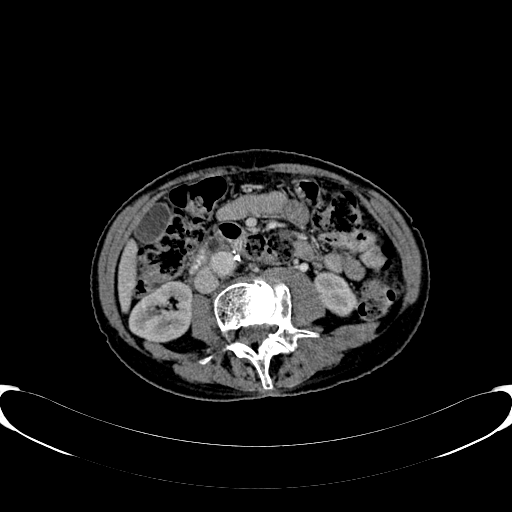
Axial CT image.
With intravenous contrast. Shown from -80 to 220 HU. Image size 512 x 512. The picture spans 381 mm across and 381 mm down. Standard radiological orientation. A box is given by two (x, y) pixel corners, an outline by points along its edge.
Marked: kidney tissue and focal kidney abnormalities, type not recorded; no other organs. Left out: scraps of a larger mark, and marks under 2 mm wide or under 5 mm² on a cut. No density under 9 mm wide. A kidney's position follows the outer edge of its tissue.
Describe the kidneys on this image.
Right kidney tissue: outline (173, 281) (180, 281) (187, 284) (192, 291) (192, 322) (187, 331) (176, 339) (163, 343) (149, 341) (134, 335) (129, 328) (129, 318) (136, 304) (148, 293) (154, 292) (163, 285). Left kidney tissue: outline (321, 273) (333, 273) (343, 277) (347, 281) (349, 287) (355, 292) (357, 303) (354, 310) (348, 316) (338, 316) (333, 314) (323, 306) (315, 290) (314, 283) (315, 278), cut through its lower pole.
No focal lesion is recorded in the left kidney on this cut.